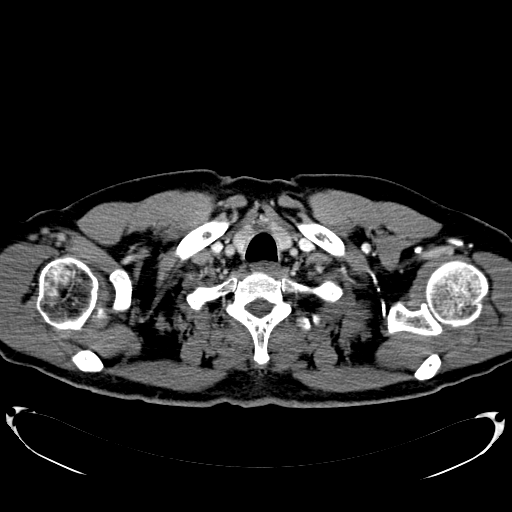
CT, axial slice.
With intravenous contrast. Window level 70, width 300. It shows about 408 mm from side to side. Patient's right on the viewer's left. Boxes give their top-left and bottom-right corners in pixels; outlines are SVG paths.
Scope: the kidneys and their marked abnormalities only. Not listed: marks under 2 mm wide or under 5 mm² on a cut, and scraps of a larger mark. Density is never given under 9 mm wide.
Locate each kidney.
This slice is roughly 30 cm above the level of the kidneys and shows no kidney.
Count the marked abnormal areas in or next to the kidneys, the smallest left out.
None.